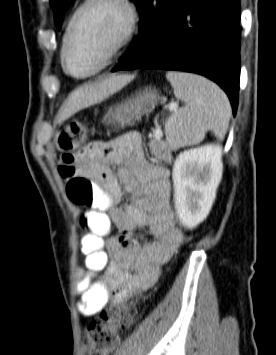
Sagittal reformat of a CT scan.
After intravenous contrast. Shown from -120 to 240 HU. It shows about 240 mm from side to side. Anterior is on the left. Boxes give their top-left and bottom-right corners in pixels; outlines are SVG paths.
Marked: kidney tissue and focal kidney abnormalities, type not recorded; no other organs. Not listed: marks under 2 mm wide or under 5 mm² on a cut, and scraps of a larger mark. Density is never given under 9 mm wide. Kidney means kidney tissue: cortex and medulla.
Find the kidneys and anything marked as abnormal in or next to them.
The left renal parenchyma is at x1=170 y1=142 x2=225 y2=230.
No focal lesion is recorded in the left kidney on this cut.